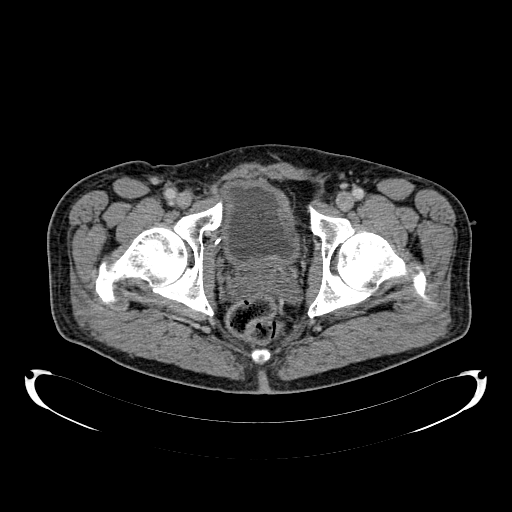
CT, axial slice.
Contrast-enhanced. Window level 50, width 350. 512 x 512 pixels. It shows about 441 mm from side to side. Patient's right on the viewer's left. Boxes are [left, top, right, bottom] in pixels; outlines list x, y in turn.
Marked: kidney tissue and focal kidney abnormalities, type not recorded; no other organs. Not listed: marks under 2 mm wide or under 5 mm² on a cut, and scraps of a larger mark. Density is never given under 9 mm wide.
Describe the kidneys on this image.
This slice is roughly 15 cm below the level of the kidneys and shows no kidney.